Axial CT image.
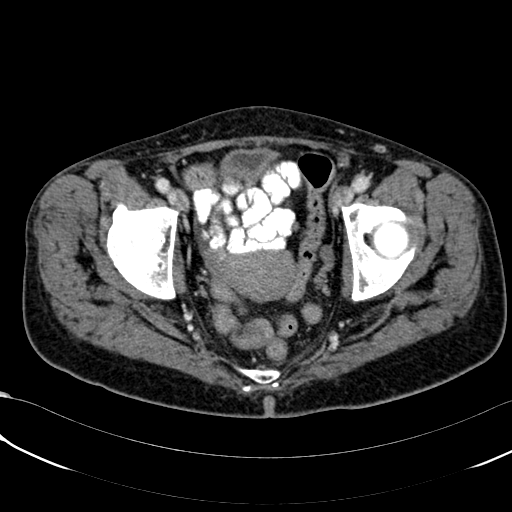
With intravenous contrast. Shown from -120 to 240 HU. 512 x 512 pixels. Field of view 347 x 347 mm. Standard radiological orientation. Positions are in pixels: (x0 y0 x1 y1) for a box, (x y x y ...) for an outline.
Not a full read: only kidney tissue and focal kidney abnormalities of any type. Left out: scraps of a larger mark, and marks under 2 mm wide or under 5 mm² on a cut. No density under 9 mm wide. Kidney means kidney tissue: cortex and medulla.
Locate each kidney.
No kidney is on this slice, which lies about 12 cm below the level of the kidneys.
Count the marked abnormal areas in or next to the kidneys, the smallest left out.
None.